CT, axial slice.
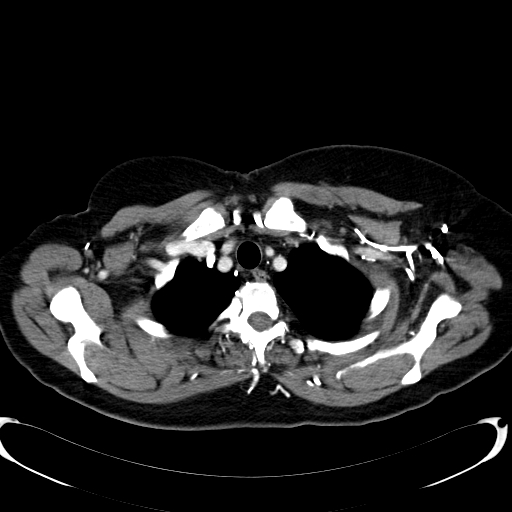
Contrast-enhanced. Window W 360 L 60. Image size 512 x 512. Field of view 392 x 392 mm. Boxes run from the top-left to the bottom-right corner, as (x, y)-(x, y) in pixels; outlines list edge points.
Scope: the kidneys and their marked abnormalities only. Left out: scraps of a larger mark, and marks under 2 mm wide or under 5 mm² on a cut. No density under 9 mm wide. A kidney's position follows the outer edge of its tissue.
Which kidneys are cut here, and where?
The slice lies above the level of the kidneys, by roughly 26 cm; no kidney tissue is cut.
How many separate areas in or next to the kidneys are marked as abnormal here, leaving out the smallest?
None.